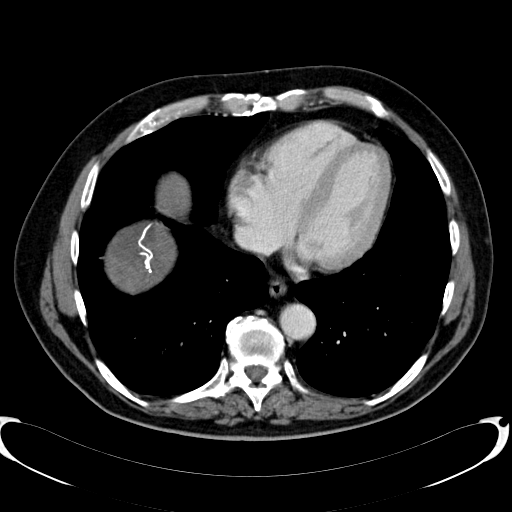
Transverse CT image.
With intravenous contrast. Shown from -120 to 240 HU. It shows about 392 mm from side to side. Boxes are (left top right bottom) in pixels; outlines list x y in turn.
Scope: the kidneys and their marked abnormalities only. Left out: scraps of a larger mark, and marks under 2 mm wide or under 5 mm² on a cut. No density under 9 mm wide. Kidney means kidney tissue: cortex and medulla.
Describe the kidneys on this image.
The slice lies above the level of the kidneys, by about 8 cm; no kidney tissue is cut.